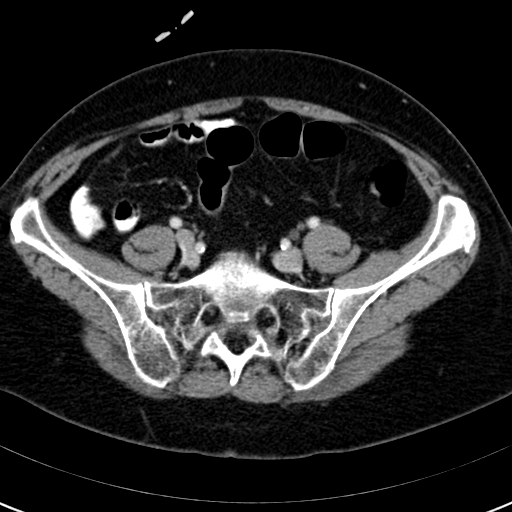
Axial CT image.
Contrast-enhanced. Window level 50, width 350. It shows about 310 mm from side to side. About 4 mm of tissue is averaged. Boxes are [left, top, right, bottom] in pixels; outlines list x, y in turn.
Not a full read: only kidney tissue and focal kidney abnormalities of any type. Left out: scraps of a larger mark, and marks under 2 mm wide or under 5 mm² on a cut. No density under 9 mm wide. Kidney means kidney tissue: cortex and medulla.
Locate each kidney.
This slice is roughly 10 cm below the level of the kidneys and shows no kidney.
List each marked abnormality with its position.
None.